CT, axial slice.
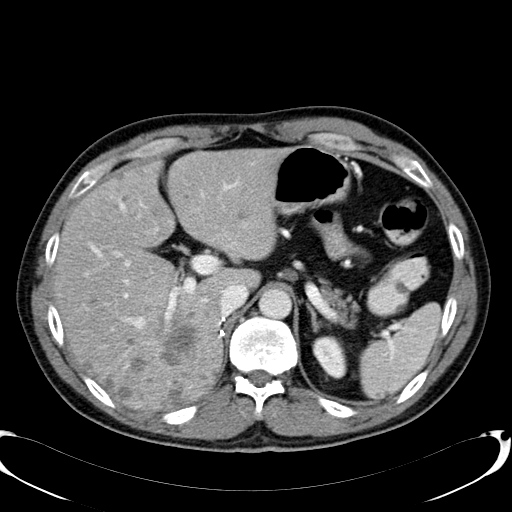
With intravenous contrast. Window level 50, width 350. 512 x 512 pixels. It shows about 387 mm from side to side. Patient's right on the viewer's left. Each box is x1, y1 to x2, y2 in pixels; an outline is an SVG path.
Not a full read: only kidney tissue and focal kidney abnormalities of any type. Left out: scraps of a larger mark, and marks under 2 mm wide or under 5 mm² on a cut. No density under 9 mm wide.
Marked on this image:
No right kidney on this image. Left kidney tissue: outline M320 337H333L334 339L337 340V342L343 348L345 362L347 363V370L345 371V374L343 377L335 378L329 376L325 372L323 367L320 365L319 361L316 359L314 353V343Z, cut through its upper third.
No lesion is recorded in the left kidney on this cut.